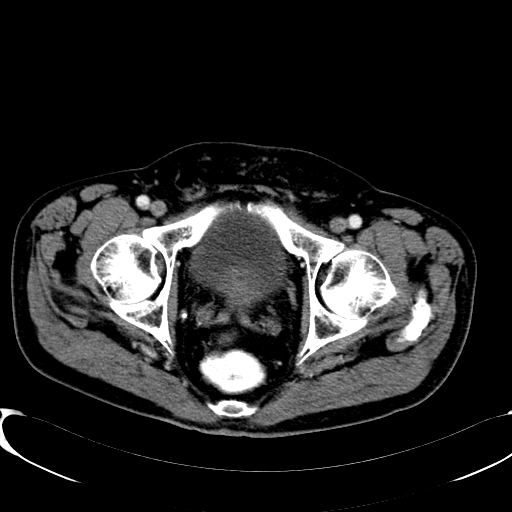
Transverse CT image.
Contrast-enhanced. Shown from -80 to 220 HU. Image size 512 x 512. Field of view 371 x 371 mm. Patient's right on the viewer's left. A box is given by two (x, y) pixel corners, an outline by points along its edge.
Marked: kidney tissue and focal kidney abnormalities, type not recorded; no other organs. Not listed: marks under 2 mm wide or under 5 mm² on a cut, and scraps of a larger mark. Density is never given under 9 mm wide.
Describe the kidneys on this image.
No kidney is on this slice, which lies about 18 cm below the level of the kidneys.